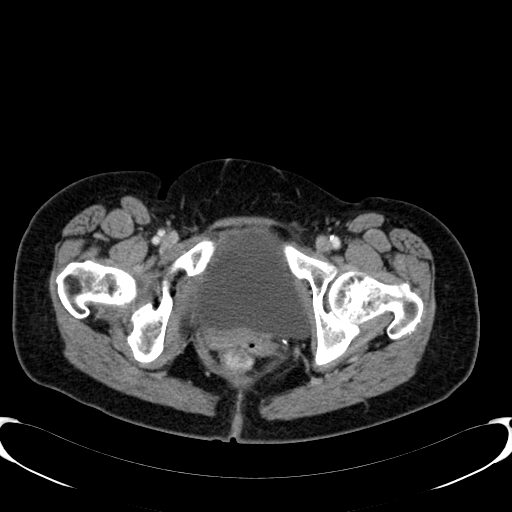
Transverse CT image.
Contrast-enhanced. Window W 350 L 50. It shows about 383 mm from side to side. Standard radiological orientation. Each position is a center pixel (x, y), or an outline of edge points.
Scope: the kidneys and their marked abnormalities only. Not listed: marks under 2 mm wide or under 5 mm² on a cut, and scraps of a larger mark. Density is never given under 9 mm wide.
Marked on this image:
The slice lies below the level of the kidneys, by about 17 cm; no kidney tissue is cut.